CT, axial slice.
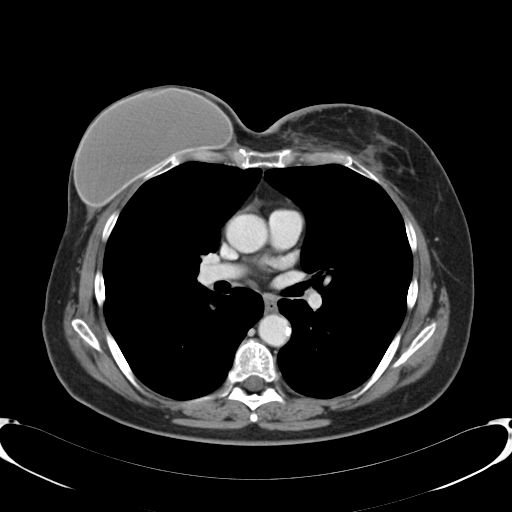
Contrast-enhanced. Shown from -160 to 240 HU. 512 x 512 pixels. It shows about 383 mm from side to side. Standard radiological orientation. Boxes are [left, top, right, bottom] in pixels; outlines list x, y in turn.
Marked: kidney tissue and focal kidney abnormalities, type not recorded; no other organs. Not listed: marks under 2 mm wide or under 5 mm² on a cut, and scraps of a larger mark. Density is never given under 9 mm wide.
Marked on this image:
No kidney is on this slice, which lies about 14 cm above the level of the kidneys.